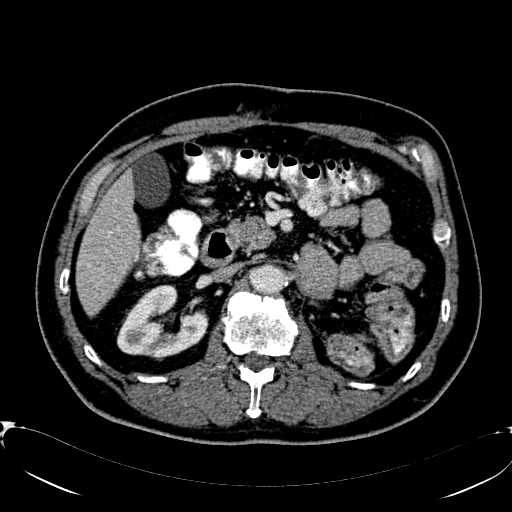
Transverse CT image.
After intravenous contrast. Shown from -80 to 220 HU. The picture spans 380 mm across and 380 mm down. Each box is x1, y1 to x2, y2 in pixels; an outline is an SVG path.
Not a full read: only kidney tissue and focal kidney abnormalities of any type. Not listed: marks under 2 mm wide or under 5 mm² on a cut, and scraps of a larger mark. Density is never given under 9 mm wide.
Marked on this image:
Right kidney tissue: x1=115 y1=284 x2=210 y2=359, at the level of its middle third. The left kidney is absent.
No lesion is recorded in the right kidney on this cut.